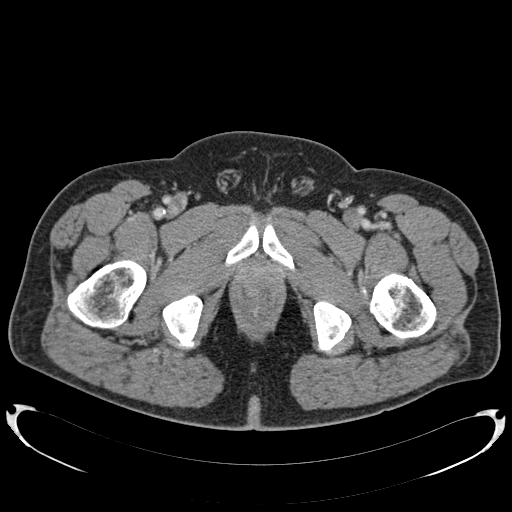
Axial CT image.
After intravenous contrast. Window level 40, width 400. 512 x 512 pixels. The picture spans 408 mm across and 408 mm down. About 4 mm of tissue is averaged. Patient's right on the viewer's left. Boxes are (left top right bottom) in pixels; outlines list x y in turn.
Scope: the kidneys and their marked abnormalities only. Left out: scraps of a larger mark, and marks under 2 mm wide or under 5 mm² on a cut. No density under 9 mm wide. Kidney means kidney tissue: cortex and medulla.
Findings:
The slice lies below the level of the kidneys, by about 18 cm; no kidney tissue is cut.